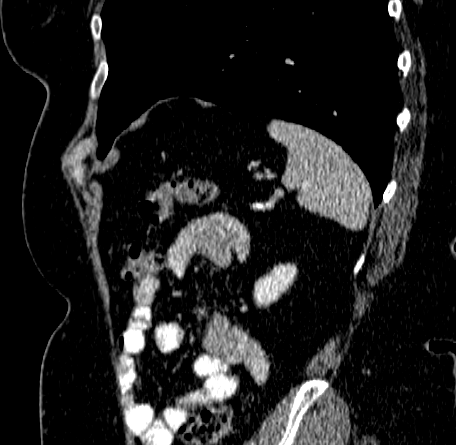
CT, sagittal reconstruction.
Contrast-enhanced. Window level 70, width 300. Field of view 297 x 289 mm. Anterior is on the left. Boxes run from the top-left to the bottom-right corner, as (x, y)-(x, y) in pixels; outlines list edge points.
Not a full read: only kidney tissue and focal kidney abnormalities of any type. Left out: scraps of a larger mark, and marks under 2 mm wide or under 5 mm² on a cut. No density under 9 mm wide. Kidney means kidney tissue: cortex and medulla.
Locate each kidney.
The left renal parenchyma is at (253, 261)-(300, 309).
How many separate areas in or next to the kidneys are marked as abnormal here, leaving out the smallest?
None.
The left kidney shows no marked lesion here.